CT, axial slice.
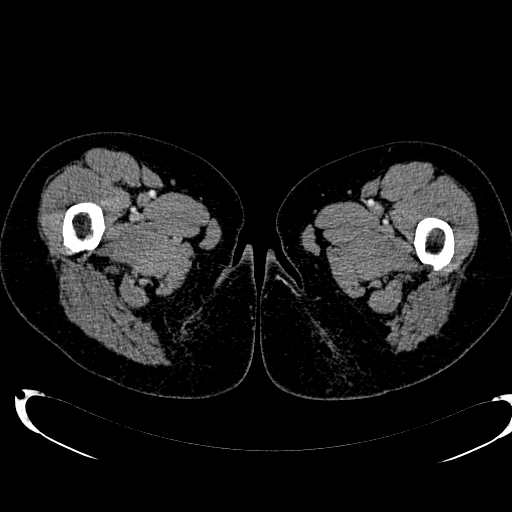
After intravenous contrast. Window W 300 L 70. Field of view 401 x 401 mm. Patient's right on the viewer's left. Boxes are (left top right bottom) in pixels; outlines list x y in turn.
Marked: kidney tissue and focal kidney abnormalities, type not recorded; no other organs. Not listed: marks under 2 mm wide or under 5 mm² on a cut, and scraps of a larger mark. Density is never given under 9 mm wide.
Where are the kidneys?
The slice lies below the level of the kidneys, by roughly 23 cm; no kidney tissue is cut.
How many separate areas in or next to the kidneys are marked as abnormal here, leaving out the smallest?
None.